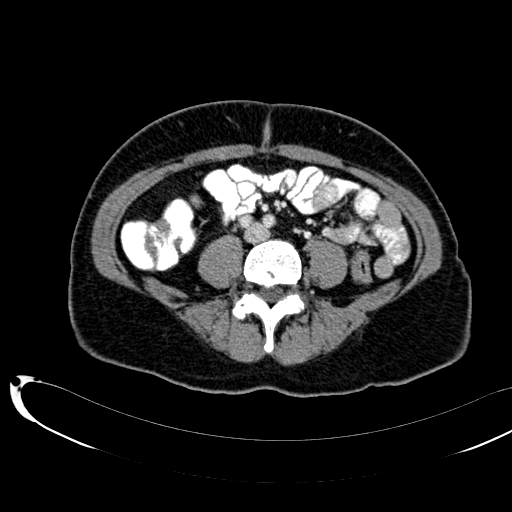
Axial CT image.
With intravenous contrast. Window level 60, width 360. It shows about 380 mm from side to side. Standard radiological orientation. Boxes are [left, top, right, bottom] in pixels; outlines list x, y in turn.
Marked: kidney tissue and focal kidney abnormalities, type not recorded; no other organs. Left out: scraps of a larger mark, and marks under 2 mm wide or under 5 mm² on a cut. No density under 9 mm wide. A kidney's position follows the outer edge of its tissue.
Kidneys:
The slice lies below the level of the kidneys, by less than 3 cm; no kidney tissue is cut.